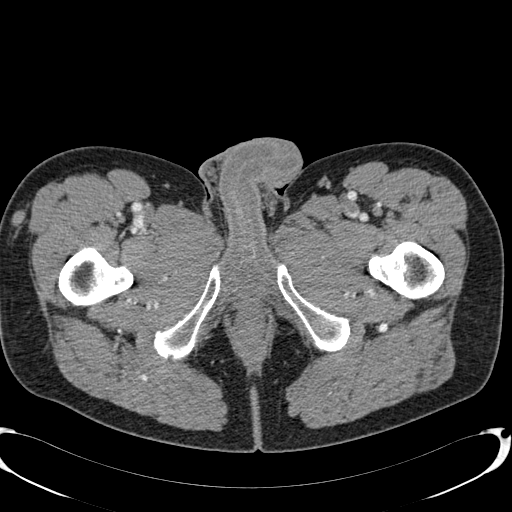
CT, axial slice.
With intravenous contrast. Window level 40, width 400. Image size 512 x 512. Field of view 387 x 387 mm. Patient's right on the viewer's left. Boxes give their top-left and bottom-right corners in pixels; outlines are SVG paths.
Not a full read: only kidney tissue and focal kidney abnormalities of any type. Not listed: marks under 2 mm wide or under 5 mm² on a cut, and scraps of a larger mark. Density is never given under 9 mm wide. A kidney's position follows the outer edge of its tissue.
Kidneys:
This slice is roughly 28 cm below the level of the kidney and shows no kidney.